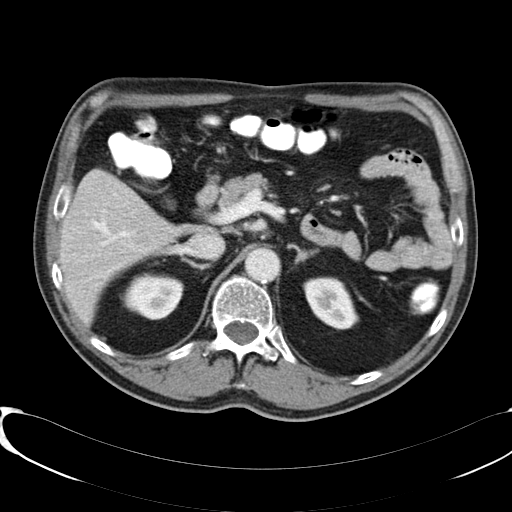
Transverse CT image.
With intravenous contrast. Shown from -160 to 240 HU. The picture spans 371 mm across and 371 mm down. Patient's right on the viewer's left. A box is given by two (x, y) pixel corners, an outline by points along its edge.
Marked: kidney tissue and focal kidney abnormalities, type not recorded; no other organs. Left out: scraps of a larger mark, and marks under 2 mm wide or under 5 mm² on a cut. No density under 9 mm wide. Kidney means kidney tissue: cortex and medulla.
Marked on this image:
Right kidney (124, 275)-(184, 322), cut through its upper third. The left renal parenchyma is at (303, 277)-(358, 331), at the level of its upper third.
No abnormality is recorded in either kidney on this cut.